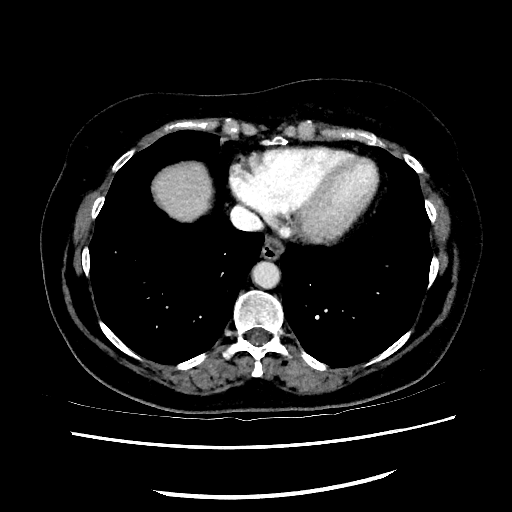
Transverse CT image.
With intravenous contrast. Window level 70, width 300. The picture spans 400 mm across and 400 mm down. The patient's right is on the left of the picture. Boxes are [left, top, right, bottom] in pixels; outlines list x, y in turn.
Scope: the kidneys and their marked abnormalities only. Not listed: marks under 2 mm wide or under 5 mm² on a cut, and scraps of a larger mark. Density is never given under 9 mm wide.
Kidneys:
The slice lies above the level of the kidneys, by about 5 cm; no kidney tissue is cut.